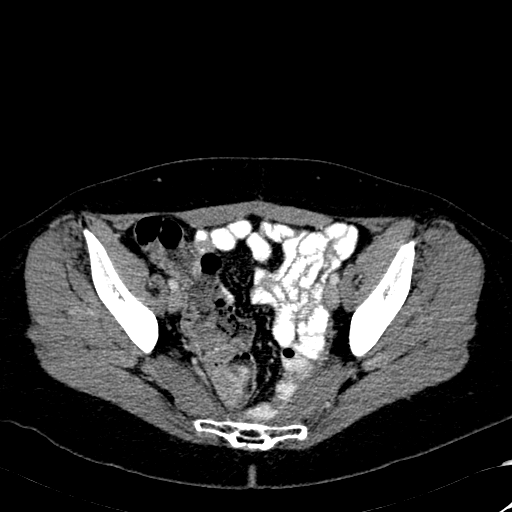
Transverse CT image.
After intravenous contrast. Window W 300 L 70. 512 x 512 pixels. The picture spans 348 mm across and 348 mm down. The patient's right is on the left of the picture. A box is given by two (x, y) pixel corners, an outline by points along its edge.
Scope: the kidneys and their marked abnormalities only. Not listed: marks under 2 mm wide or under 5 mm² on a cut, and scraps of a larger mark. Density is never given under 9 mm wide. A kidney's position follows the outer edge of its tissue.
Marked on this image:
The slice lies below the level of the kidneys, by about 9 cm; no kidney tissue is cut.